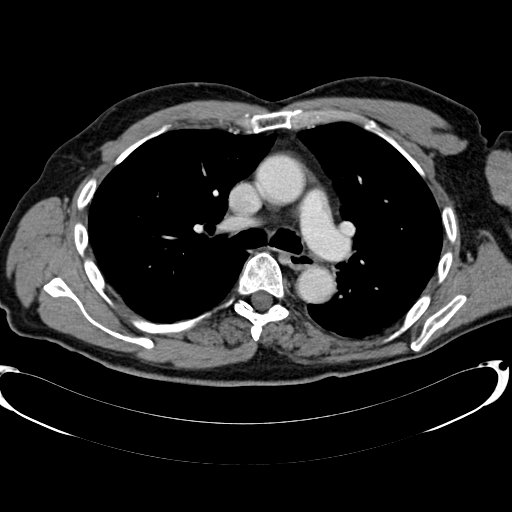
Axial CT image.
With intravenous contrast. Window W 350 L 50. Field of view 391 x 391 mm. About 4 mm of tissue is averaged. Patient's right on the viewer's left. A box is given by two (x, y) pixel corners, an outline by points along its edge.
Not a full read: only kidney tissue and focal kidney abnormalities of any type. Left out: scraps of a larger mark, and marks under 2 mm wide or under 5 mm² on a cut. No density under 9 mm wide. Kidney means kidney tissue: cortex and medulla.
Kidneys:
The slice lies above the level of the kidneys, by roughly 18 cm; no kidney tissue is cut.